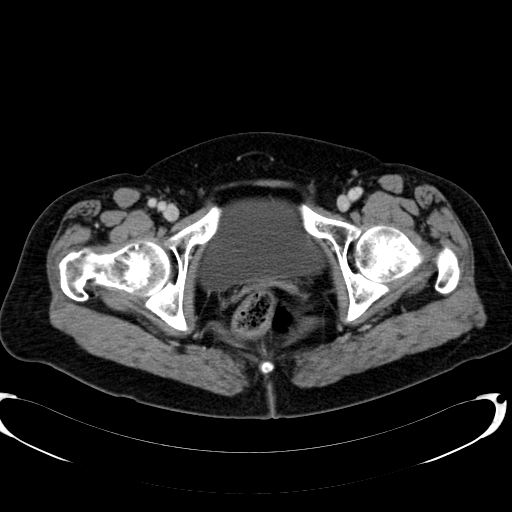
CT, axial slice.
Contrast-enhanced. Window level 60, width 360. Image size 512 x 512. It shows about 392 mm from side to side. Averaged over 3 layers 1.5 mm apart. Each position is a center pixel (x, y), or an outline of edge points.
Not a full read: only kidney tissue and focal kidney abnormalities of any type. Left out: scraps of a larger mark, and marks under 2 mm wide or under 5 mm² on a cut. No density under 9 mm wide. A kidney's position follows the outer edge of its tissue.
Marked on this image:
No kidney is on this slice, which lies about 17 cm below the level of the kidneys.